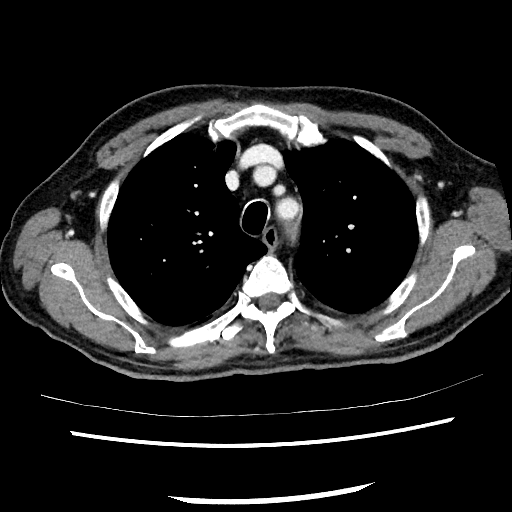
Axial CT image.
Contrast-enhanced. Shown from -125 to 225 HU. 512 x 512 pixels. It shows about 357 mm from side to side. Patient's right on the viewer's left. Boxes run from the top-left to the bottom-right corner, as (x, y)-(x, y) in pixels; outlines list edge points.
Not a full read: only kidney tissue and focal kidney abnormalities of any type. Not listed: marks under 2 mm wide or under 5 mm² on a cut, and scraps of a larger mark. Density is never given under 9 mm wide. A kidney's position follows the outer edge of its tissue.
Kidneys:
The slice lies above the level of the kidneys, by roughly 19 cm; no kidney tissue is cut.